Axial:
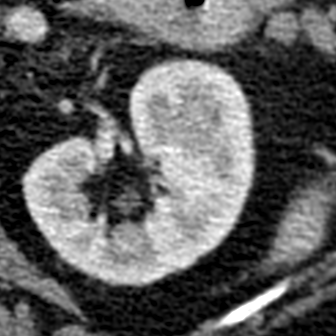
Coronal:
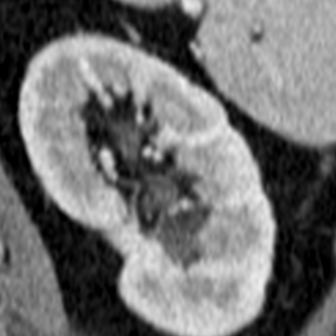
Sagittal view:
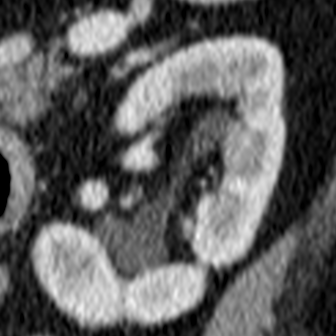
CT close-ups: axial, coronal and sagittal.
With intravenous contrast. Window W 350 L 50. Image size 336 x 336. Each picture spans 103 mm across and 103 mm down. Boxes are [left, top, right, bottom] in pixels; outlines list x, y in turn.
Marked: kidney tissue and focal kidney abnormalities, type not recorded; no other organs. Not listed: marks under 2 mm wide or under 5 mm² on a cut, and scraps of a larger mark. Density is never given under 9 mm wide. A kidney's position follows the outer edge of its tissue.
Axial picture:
Left kidney tissue: outline [166, 62, 202, 62, 206, 65, 216, 65, 228, 71, 228, 74, 242, 88, 242, 93, 247, 96, 250, 104, 250, 115, 253, 118, 253, 148, 256, 153, 253, 163, 253, 182, 250, 185, 250, 193, 247, 199, 242, 201, 242, 209, 234, 223, 233, 229, 223, 237, 222, 243, 217, 248, 203, 254, 194, 265, 172, 271, 165, 278, 148, 284, 117, 284, 111, 281, 103, 281, 98, 279, 94, 273, 89, 273, 75, 265, 70, 265, 66, 258, 62, 257, 61, 253, 48, 243, 47, 236, 39, 231, 28, 209, 25, 180, 31, 164, 40, 153, 48, 150, 53, 145, 68, 141, 71, 136, 82, 136, 84, 141, 94, 146, 94, 176, 86, 182, 86, 195, 94, 203, 94, 214, 105, 222, 107, 229, 134, 227, 139, 221, 144, 221, 154, 211, 157, 198, 164, 196, 168, 192, 168, 188, 165, 184, 165, 174, 162, 168, 155, 164, 151, 157, 138, 146, 138, 139, 132, 126, 132, 88, 138, 82, 138, 79, 146, 74, 149, 68, 155, 65, 163, 65].
- Area marked in the left renal sinus, outline [120, 180, 131, 180, 138, 187, 143, 197, 143, 200, 146, 203, 146, 209, 140, 218, 125, 218, 121, 214, 116, 204, 116, 201, 113, 198, 113, 187]; as with every area marked in the sinus, lesion and collecting system are not told apart; marked on only a few slices.
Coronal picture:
Left kidney [16, 29, 278, 335].
- Area marked in the left renal sinus, at point (125, 141); marked on only a few slices.
- Area marked in the left renal sinus, outline [149, 175, 176, 175, 178, 176, 178, 180, 177, 183, 161, 199, 159, 200, 141, 200, 139, 198, 143, 190, 146, 188, 146, 187, 143, 183, 145, 177]; seen only at its margin on this cut.
- Marked area at the sinus of the left kidney, outline [180, 220, 188, 221, 190, 228, 190, 233, 184, 237, 186, 242, 184, 244, 160, 244, 156, 241, 154, 238, 154, 231, 156, 229, 163, 229, 176, 221].
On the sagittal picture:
Left kidney tissue: outline [235, 33, 258, 34, 265, 38, 279, 52, 284, 71, 284, 90, 281, 99, 284, 117, 284, 149, 281, 165, 267, 206, 245, 255, 221, 268, 209, 270, 203, 283, 202, 293, 196, 304, 177, 317, 165, 319, 160, 323, 144, 324, 137, 319, 121, 317, 106, 324, 84, 324, 78, 319, 69, 316, 47, 295, 42, 286, 42, 281, 34, 269, 35, 241, 43, 230, 60, 220, 67, 220, 83, 229, 92, 230, 98, 236, 103, 252, 112, 267, 124, 279, 130, 279, 142, 269, 148, 268, 153, 264, 192, 262, 195, 259, 195, 250, 189, 235, 193, 230, 200, 200, 207, 192, 216, 188, 226, 169, 227, 132, 232, 123, 237, 119, 235, 105, 231, 102, 221, 101, 212, 92, 191, 92, 175, 102, 162, 121, 149, 122, 140, 131, 127, 131, 120, 127, 117, 122, 117, 115, 120, 107, 126, 101, 132, 85, 154, 63, 161, 62, 168, 53, 176, 52, 188, 43, 197, 43, 205, 38, 218, 38, 226, 34].
- Area marked in the left renal sinus, outline [174, 178, 181, 182, 176, 188, 176, 192, 185, 197, 178, 202, 178, 204, 183, 208, 169, 210, 166, 213, 166, 218, 160, 222, 164, 226, 164, 233, 159, 237, 164, 241, 169, 257, 159, 259, 151, 265, 120, 263, 112, 251, 116, 247, 107, 243, 112, 232, 111, 226, 122, 224, 132, 215, 138, 213, 138, 211, 126, 209, 125, 206, 144, 204, 146, 202, 145, 197, 153, 192, 156, 181].
- Area marked in the left renal sinus, at [160, 163, 194, 179].
- Marked area at the sinus of the left kidney, at point (199, 141); drawn on only a few slices.
The marked area at [111, 178, 148, 220] (axial), point (125, 141) (coronal) and point (199, 141) (sagittal) is one and the same: left renal sinus, marked on only a few slices.